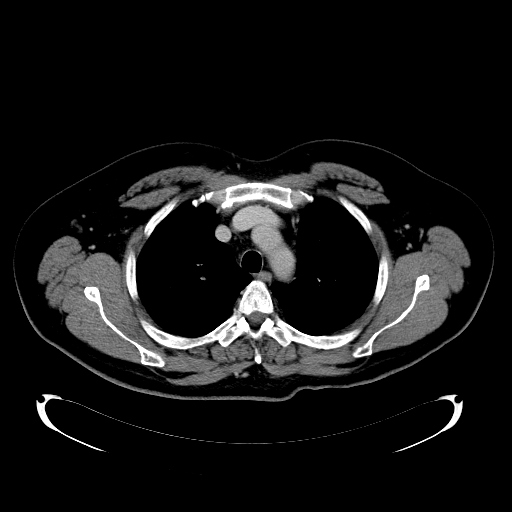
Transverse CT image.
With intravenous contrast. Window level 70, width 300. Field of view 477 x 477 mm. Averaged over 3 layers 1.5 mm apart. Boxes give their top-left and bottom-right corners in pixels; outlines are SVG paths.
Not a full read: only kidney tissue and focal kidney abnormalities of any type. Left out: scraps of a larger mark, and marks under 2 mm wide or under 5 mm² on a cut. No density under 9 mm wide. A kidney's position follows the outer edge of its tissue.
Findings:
This slice is about 21 cm above the level of the kidneys and shows no kidney.